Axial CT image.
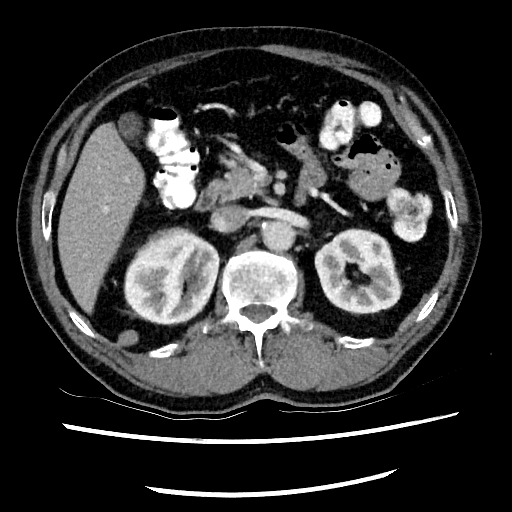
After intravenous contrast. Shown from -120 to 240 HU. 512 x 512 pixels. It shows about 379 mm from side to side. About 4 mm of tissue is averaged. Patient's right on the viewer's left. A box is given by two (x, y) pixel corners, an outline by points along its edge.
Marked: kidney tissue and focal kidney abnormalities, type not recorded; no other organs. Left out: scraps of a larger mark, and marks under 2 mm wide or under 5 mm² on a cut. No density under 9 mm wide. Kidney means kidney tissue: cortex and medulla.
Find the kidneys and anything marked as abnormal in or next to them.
Right kidney tissue: (123, 230)-(221, 326). Left kidney tissue: (313, 228)-(403, 315).
| Finding and side | Description | Size on this cut | Attenuation | Position |
|---|---|---|---|---|
| mass next to the right kidney | seen only at its margin on this cut; probably arising from the adrenal gland | - | - | (149, 230)-(169, 243) |
No focal abnormality is marked in the left kidney on this image.